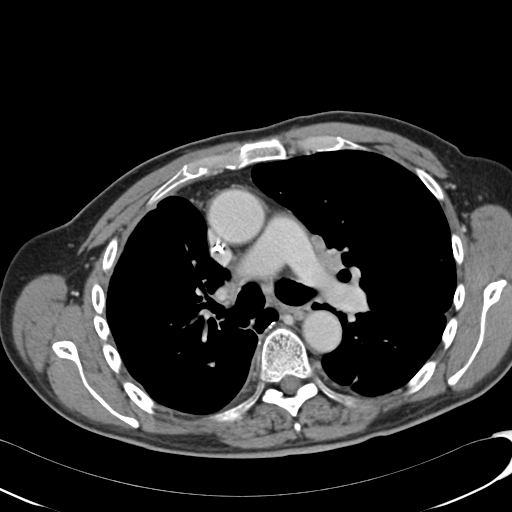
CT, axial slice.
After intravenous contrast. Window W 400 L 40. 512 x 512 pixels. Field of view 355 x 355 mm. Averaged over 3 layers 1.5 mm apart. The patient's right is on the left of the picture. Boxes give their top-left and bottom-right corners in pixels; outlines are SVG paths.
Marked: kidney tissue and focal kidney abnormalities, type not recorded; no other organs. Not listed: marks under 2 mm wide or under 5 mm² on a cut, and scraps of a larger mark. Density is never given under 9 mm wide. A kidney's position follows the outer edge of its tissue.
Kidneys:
The slice lies above the level of the kidneys, by roughly 15 cm; no kidney tissue is cut.